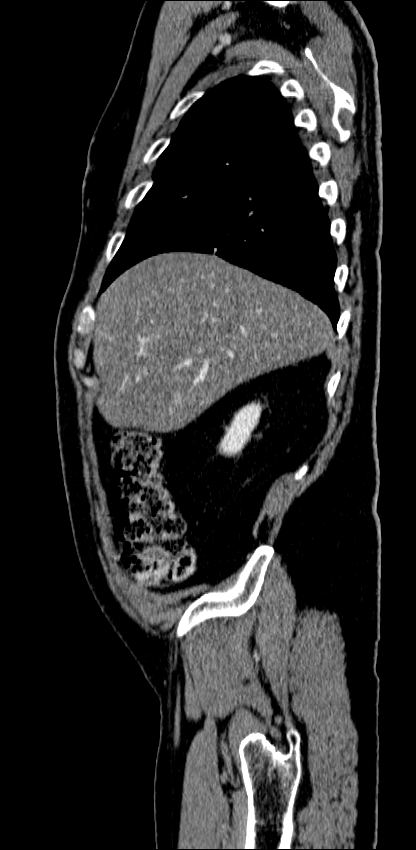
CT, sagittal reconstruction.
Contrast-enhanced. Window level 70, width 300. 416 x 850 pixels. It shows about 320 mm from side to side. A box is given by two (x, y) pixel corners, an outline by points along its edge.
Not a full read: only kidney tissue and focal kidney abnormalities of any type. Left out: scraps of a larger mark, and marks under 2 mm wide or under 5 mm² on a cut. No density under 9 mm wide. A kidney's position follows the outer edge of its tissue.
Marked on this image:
The right renal parenchyma is at (217, 401)-(263, 456).
No focal abnormality is marked in the right kidney on this image.